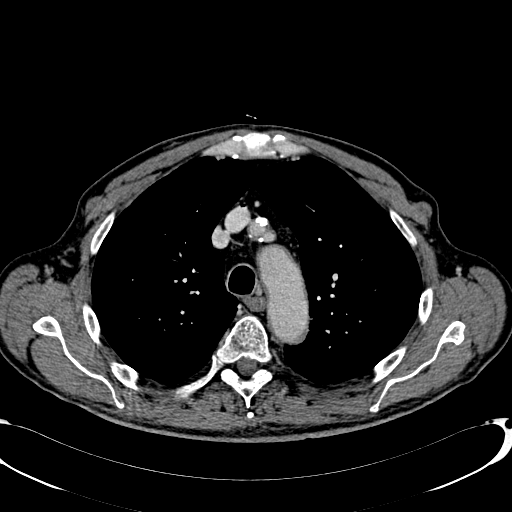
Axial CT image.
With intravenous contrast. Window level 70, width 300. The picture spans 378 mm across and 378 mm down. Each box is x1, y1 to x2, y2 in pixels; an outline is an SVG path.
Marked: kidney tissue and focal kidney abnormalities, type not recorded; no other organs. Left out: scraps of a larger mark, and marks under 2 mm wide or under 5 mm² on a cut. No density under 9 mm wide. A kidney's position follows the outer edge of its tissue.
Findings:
This slice is about 23 cm above the level of the kidneys and shows no kidney.